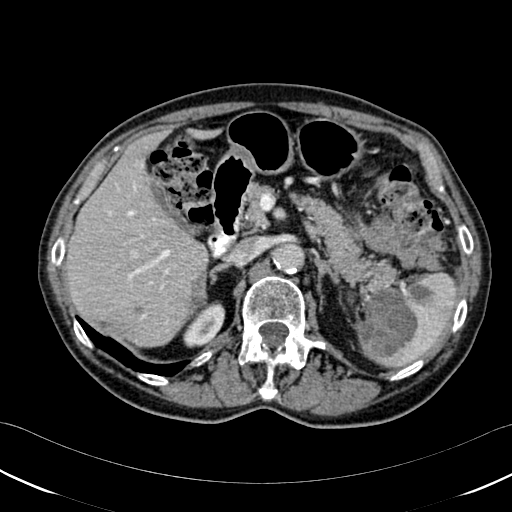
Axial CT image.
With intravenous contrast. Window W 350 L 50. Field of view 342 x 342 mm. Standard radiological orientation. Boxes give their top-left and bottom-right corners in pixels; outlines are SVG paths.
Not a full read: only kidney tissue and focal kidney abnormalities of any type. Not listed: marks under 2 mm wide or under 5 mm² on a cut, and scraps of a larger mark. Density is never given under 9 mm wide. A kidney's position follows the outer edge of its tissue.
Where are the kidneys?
The right renal parenchyma is at x1=182 y1=303 x2=227 y2=348; the slice crosses its upper pole. The left kidney ends at about this level.
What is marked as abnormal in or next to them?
No lesion is recorded in the right kidney on this cut.